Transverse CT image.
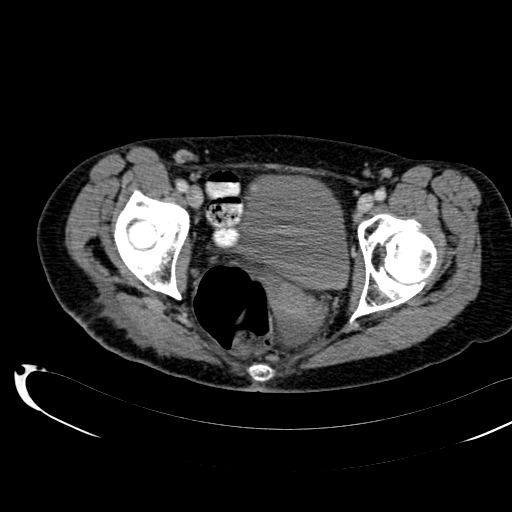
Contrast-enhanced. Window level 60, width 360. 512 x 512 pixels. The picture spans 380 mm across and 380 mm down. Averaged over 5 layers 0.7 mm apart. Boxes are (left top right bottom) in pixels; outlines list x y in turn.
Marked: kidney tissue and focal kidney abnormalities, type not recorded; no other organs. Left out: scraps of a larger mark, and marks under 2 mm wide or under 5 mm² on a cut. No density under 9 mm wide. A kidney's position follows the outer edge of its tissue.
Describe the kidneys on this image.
The slice lies below the level of the kidneys, by about 18 cm; no kidney tissue is cut.